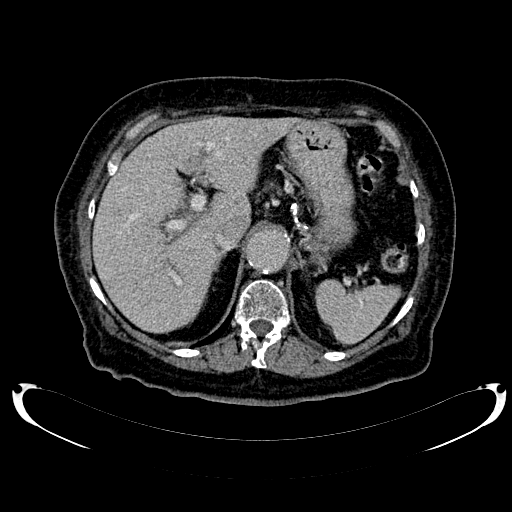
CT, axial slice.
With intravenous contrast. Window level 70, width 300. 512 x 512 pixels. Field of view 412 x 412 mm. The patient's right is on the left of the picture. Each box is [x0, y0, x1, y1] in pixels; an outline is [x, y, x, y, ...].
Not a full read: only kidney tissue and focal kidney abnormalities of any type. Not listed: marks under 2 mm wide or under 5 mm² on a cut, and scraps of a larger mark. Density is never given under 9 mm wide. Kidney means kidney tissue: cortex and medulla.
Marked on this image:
The slice lies above the level of the kidneys, by less than 3 cm; no kidney tissue is cut.